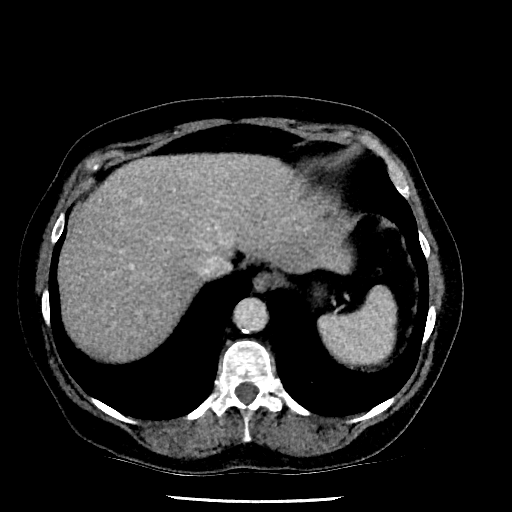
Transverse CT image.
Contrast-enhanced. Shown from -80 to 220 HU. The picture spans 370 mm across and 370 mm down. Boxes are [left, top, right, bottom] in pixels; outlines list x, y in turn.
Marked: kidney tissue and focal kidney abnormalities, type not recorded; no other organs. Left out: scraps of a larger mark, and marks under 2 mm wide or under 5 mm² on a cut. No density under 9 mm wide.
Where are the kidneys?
No kidney is on this slice, which lies about 4 cm above the level of the kidneys.
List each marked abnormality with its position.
None.